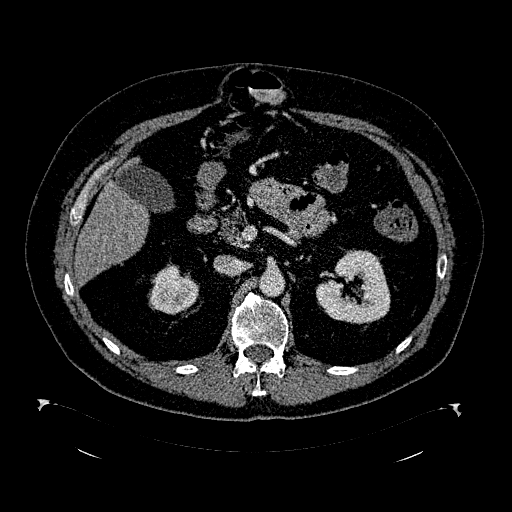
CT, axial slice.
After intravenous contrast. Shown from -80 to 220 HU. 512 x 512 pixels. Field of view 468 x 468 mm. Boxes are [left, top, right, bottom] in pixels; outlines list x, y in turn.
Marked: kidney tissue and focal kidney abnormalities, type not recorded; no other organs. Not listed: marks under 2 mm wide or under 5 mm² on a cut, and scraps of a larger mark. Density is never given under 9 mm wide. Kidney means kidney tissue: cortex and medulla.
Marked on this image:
Right kidney tissue: [149, 264, 200, 316], at the level of its upper pole. The left renal parenchyma is at [314, 248, 393, 325].
No focal abnormality is recorded in either kidney on this cut.